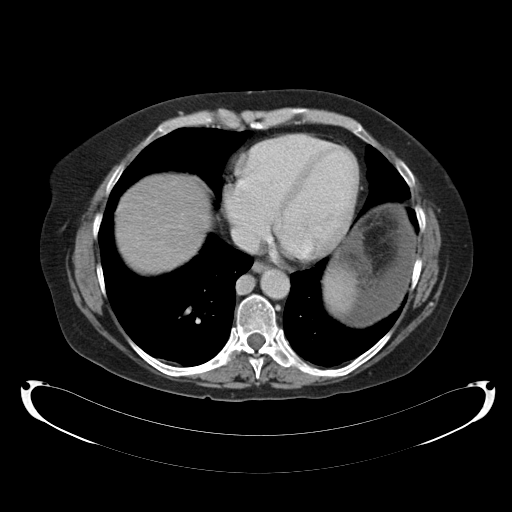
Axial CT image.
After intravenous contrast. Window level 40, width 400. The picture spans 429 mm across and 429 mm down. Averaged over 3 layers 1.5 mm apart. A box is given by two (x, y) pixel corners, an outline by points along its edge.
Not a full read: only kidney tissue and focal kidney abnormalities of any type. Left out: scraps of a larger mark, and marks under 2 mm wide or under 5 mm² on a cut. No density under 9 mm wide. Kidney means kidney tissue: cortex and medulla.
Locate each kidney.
This slice is roughly 7 cm above the level of the kidney and shows no kidney.
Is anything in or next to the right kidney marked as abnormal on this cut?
No.
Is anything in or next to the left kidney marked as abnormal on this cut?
No.